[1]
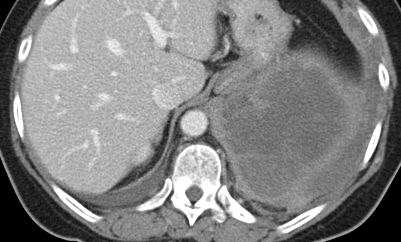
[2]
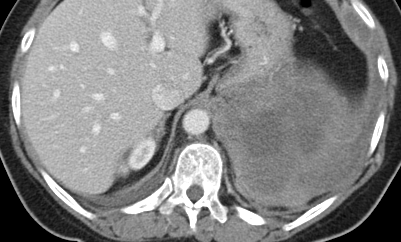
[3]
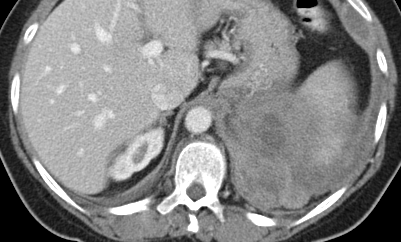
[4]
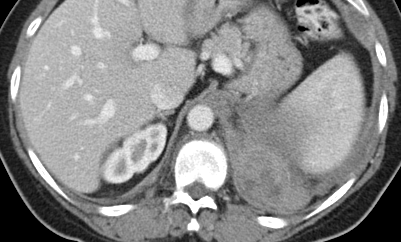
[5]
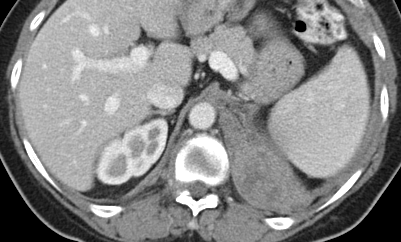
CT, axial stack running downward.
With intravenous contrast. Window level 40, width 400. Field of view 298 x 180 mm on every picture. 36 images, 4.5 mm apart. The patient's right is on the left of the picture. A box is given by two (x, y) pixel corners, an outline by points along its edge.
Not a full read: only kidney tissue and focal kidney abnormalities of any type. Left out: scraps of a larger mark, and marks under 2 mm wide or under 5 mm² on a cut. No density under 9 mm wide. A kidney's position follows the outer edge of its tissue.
The right kidney comes into view on image 1. Image 1: right kidney (134, 146)-(154, 166). Images 1 to 5: no abnormality recorded.
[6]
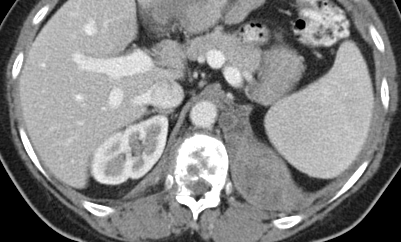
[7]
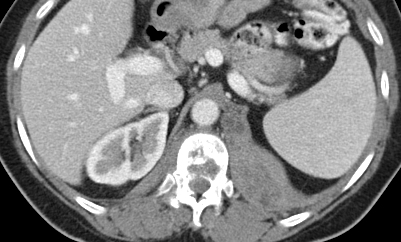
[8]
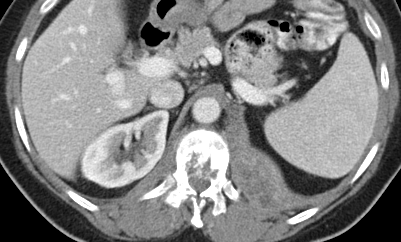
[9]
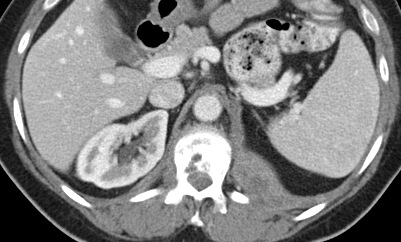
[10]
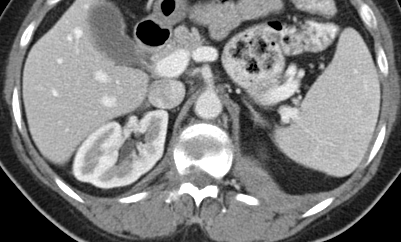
Image 6: right kidney (89, 113)-(170, 187). No abnormality is marked on images 6 to 10.
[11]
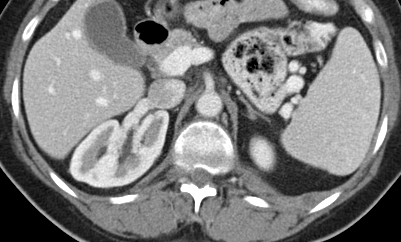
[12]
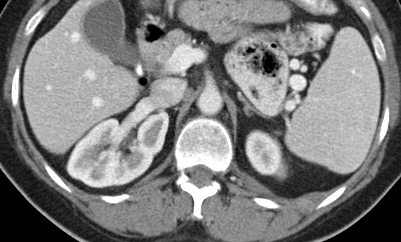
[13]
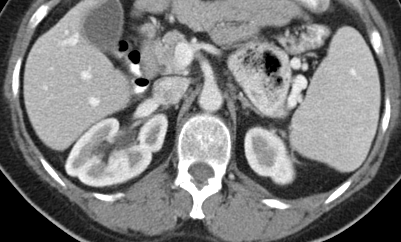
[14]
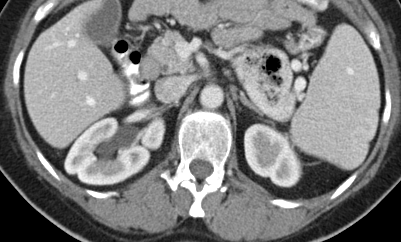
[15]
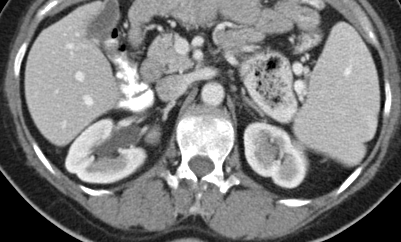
The left kidney comes into view on image 11. Image 15: left kidney (242, 121)-(309, 190). No abnormality is marked on images 11 to 15.
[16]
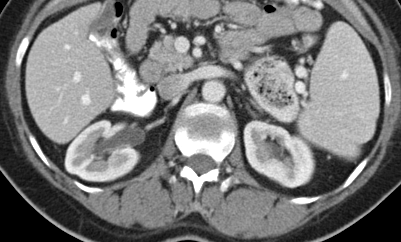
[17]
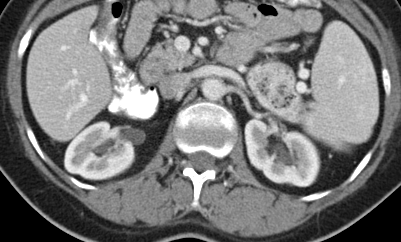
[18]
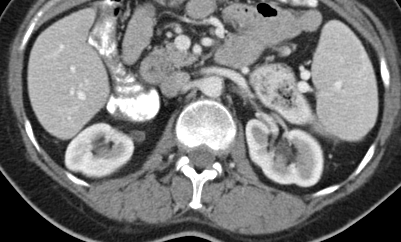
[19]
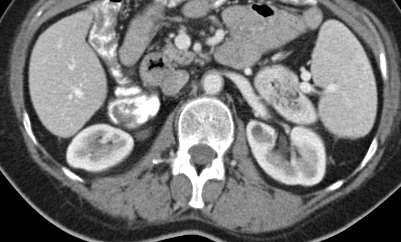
Image 18: right kidney (63, 122)-(136, 178) and left kidney (244, 118)-(325, 189). Images 16 to 19: no abnormality recorded.
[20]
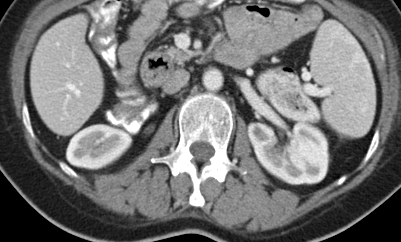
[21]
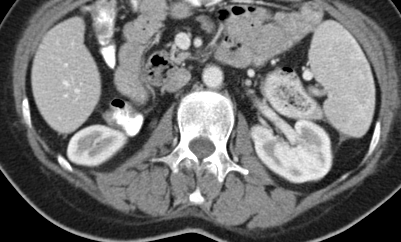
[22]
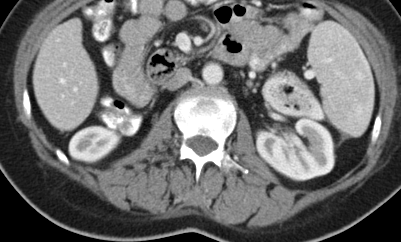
On image 21, right kidney (66, 123)-(128, 169) and left kidney (248, 119)-(334, 184). Images 20 to 22: no abnormality recorded.
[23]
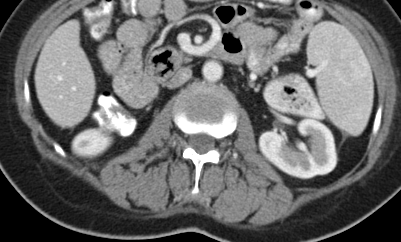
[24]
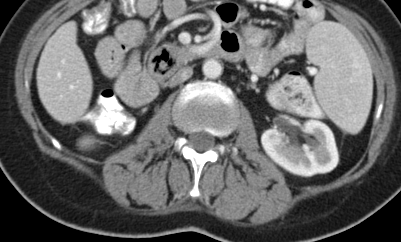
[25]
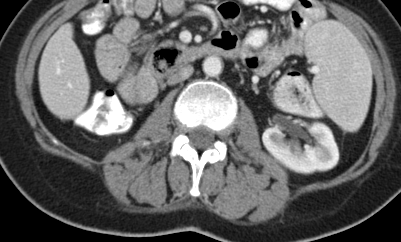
On image 25, left kidney (260, 121)-(341, 175). Images 23 to 25: no abnormality recorded. The right kidney ends on image 23.
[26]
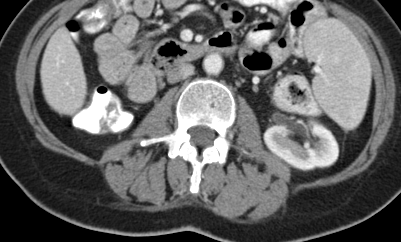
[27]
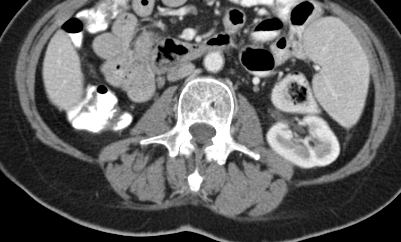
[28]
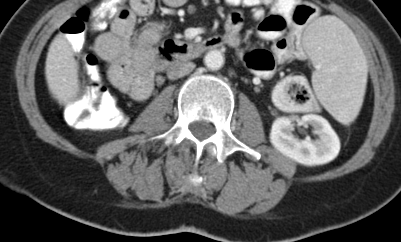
On image 26, left kidney (262, 121)-(341, 172). Images 26 to 28: no abnormality recorded.
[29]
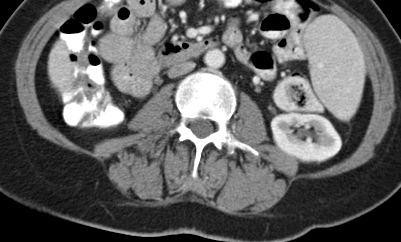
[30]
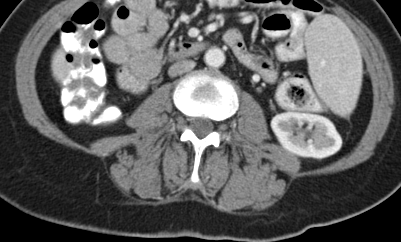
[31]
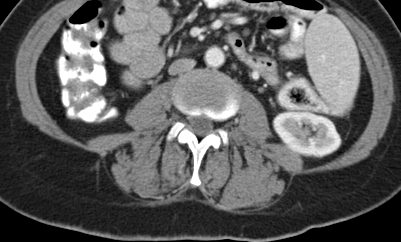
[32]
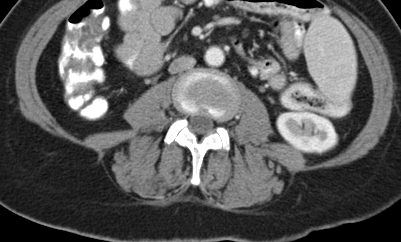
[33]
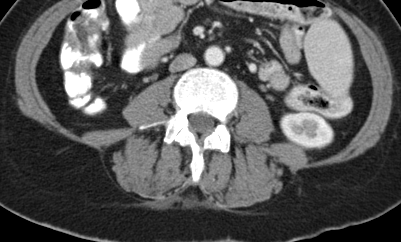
Image 33: left kidney (279, 110)-(336, 151). No abnormality is marked on images 29 to 33.
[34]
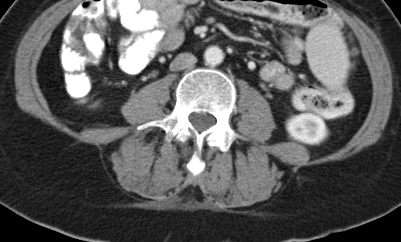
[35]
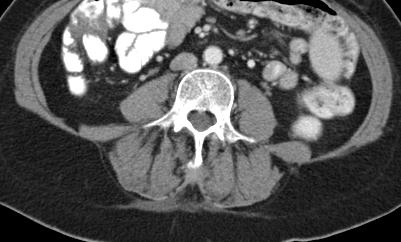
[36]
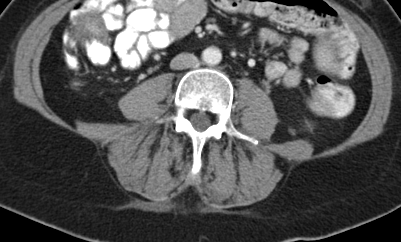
Images 34 to 36: no abnormality recorded. Left kidney: last seen on image 35.
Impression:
Right kidney: about 11.5 cm long, about 150 mL of kidney tissue, no marked abnormalities.
Left kidney: about 12.5 cm long, about 140 mL of kidney tissue, no marked abnormalities.